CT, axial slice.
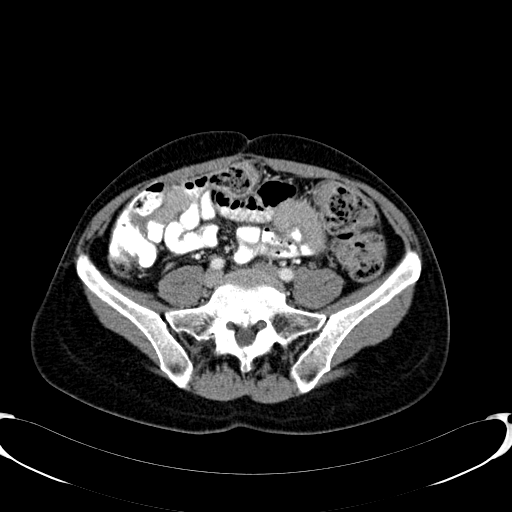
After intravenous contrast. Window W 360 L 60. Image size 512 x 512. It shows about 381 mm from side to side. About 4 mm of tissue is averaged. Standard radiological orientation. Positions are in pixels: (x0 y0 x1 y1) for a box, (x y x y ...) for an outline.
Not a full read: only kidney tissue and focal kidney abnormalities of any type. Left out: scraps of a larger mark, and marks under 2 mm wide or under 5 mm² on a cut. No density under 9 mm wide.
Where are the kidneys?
This slice is roughly 6 cm below the level of the kidneys and shows no kidney.
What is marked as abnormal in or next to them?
None.